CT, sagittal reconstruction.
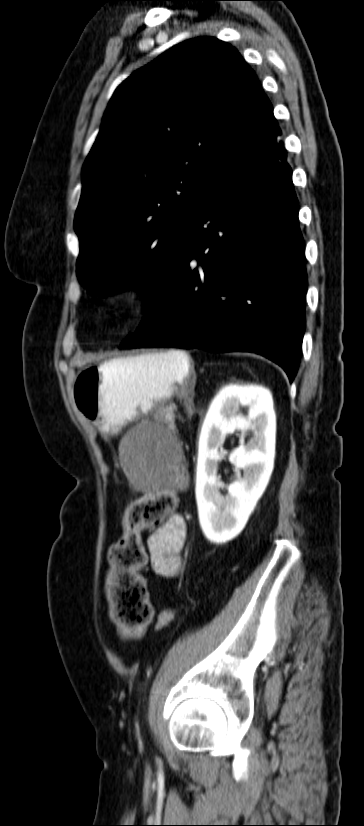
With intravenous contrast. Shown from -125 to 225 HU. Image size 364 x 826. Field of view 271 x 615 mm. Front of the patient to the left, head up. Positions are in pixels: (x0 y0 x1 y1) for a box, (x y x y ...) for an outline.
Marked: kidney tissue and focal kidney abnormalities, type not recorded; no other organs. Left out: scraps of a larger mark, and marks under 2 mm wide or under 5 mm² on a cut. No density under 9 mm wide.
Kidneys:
Left kidney tissue: (194 383 278 546).
No focal abnormality is recorded in the left kidney on this cut.